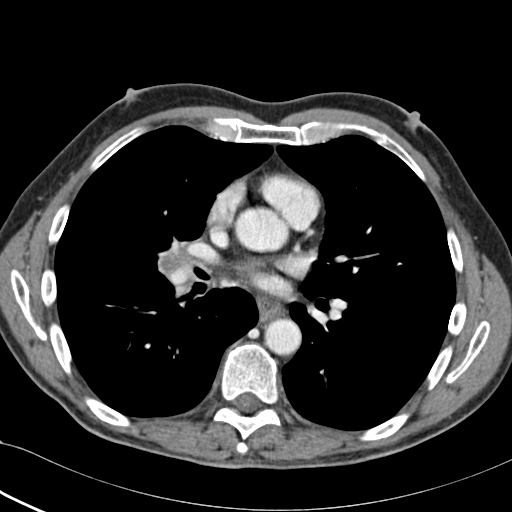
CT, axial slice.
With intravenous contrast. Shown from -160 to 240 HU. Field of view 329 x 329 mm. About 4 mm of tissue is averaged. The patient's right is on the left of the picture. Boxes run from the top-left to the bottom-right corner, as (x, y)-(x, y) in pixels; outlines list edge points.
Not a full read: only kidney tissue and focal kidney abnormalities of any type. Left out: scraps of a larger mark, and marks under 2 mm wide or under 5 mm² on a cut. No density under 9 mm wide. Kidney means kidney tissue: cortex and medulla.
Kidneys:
This slice is about 13 cm above the level of the kidney and shows no kidney.